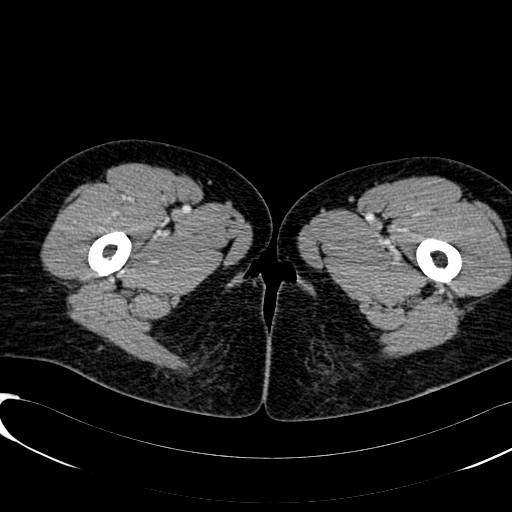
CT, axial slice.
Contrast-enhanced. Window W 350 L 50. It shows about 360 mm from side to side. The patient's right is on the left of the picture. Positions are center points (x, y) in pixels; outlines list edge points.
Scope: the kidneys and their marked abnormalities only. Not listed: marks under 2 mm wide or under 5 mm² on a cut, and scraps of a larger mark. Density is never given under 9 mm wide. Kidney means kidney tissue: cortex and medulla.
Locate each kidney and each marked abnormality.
The slice lies below the level of the kidneys, by roughly 26 cm; no kidney tissue is cut.